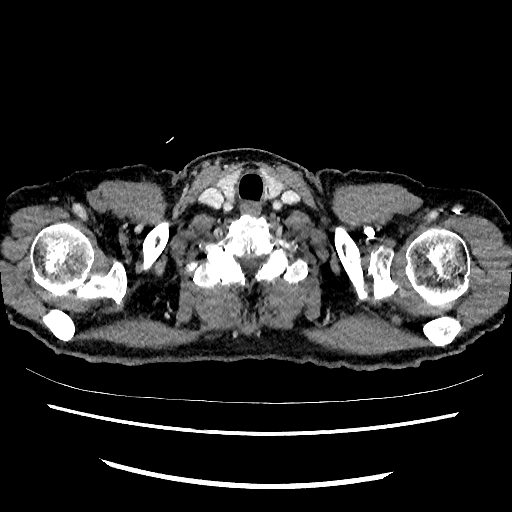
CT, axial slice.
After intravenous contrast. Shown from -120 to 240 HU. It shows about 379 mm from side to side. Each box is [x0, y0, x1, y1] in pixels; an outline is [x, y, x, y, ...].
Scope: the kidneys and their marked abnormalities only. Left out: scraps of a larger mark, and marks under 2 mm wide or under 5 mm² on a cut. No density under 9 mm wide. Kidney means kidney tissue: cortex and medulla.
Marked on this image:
This slice is roughly 30 cm above the level of the kidneys and shows no kidney.